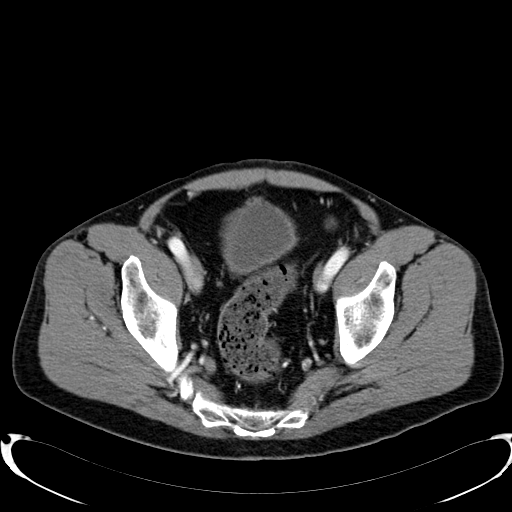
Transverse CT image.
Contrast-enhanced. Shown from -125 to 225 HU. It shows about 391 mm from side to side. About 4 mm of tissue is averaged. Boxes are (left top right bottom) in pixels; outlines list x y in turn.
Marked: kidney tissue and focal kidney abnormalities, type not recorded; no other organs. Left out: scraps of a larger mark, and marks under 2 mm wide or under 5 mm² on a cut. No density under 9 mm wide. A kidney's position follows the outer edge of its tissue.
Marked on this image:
No kidney is on this slice, which lies roughly 12 cm below the level of the kidney.